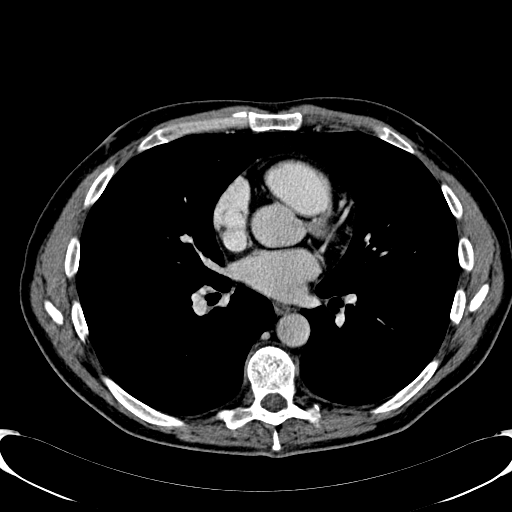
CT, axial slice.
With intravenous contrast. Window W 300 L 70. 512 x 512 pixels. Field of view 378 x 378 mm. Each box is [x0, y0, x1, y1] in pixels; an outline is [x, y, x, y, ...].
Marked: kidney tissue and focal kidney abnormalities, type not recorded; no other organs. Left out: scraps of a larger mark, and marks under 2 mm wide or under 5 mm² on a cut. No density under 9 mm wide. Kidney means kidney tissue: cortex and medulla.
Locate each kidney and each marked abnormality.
This slice is roughly 13 cm above the level of the kidney and shows no kidney.